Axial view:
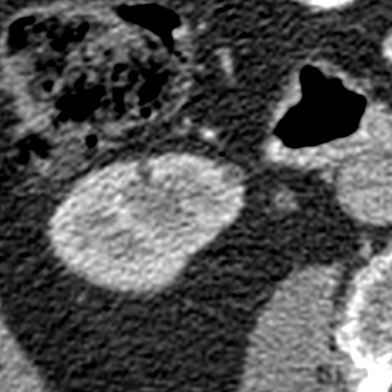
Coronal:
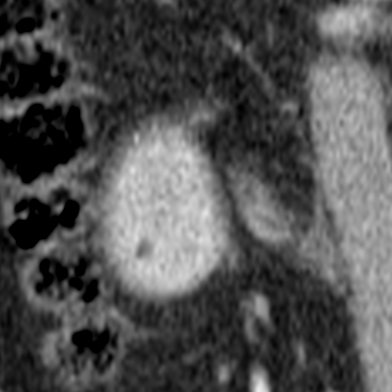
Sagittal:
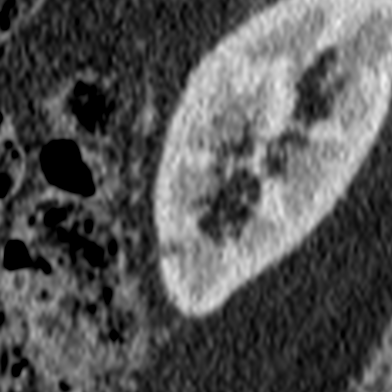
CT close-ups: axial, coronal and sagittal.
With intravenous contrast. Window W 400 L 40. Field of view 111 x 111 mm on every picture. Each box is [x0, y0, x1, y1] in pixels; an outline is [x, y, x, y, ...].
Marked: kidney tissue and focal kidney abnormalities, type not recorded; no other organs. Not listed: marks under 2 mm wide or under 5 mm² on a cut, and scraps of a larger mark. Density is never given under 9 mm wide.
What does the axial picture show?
Right kidney tissue: outline [169, 153, 188, 153, 197, 159, 206, 159, 222, 167, 222, 177, 228, 183, 241, 183, 242, 209, 239, 215, 221, 233, 218, 233, 208, 243, 203, 244, 198, 253, 185, 266, 185, 269, 167, 287, 161, 287, 157, 290, 126, 290, 123, 287, 109, 287, 98, 280, 89, 280, 83, 274, 72, 270, 61, 259, 52, 230, 54, 228, 54, 215, 58, 207, 77, 188, 78, 181, 89, 173, 95, 173, 109, 166, 128, 163, 132, 160, 136, 162, 135, 174, 146, 182, 152, 172, 146, 161, 156, 156, 166, 156], at the level of its lower third.
- The right kidney has a focal abnormality of 0.6 x 0.5 cm, anterior part, at [133, 158, 154, 184].
- 0.8 x 0.6 cm focal abnormality of the right kidney, anteromedial part, at [220, 161, 248, 185].
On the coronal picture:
Right kidney tissue: outline [141, 131, 183, 131, 192, 143, 196, 160, 212, 186, 213, 193, 223, 203, 228, 217, 228, 244, 219, 253, 217, 265, 209, 273, 208, 277, 195, 288, 169, 300, 147, 299, 130, 289, 109, 258, 105, 246, 105, 196, 108, 186, 112, 174, 121, 160, 122, 153, 131, 139].
Right renal focal abnormality, at [133, 241, 152, 259]; under 5 mm on this cut.
The right kidney has a focal abnormality of 0.6 x 0.5 cm, medial lower third, at [219, 245, 244, 266].
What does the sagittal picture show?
Right kidney tissue: outline [280, 0, 391, 0, 391, 100, 390, 108, 376, 137, 362, 158, 357, 172, 334, 209, 320, 225, 313, 227, 285, 257, 279, 259, 270, 268, 262, 271, 256, 279, 246, 281, 232, 292, 218, 311, 204, 317, 187, 317, 177, 311, 169, 300, 160, 272, 160, 260, 167, 258, 178, 250, 178, 246, 175, 243, 160, 244, 159, 228, 156, 221, 155, 196, 163, 158, 163, 148, 166, 143, 166, 133, 176, 106, 195, 77, 203, 58, 238, 26].
The right kidney has a focal abnormality of 0.6 x 0.4 cm, anterior lower third, at [156, 240, 181, 260].
Axial [133, 158, 154, 184], coronal [133, 241, 152, 259] and sagittal [156, 240, 181, 260] show the same focal abnormality: right kidney, anterior lower third, transverse 5 mm, AP 6 mm, craniocaudal 5 mm.